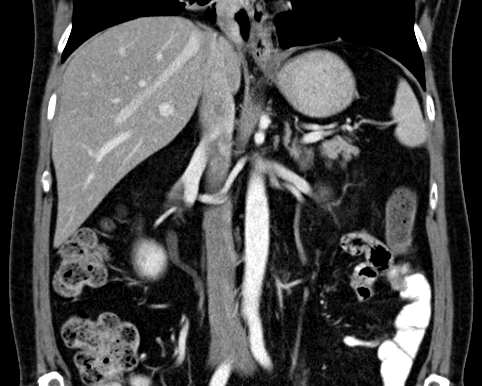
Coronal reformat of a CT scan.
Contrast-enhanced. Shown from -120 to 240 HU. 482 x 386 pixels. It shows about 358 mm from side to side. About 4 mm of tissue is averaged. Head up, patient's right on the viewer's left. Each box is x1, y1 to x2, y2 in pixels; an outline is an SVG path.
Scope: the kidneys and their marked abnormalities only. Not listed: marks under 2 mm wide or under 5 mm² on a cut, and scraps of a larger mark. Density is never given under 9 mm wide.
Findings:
Right kidney tissue: outline M142 242H152L160 248L165 254V264L163 269L155 277L144 276L139 271L137 262L135 259V252L137 245Z. No left kidney on this image.
No focal abnormality is marked in the right kidney on this image.